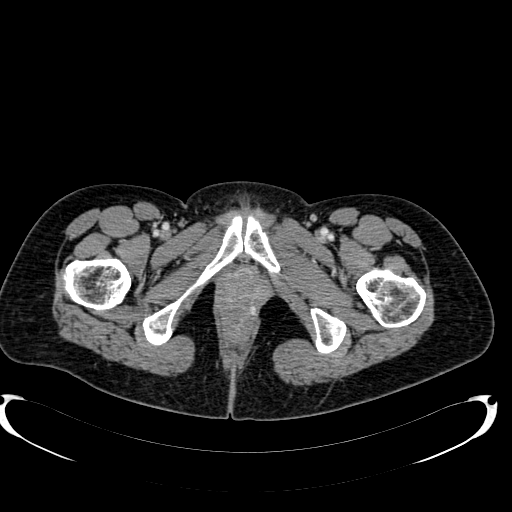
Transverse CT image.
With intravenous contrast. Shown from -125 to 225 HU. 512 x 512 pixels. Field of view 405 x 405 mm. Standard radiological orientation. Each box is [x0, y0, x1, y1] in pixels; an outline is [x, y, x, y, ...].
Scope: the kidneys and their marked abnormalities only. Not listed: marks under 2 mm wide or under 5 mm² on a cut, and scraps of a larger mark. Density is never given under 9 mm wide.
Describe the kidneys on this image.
No kidney is on this slice, which lies about 22 cm below the level of the kidney.